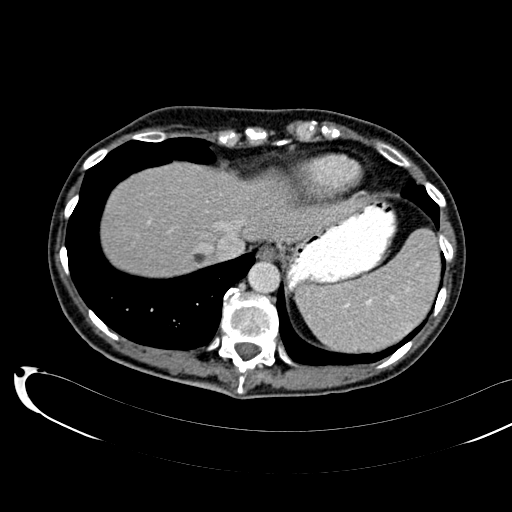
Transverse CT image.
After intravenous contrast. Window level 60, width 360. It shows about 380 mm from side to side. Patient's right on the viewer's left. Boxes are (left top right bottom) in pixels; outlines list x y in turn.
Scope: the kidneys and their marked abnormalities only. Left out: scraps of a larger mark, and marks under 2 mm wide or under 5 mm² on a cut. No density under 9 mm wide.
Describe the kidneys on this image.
This slice is less than 3 cm above the level of the kidneys and shows no kidney.